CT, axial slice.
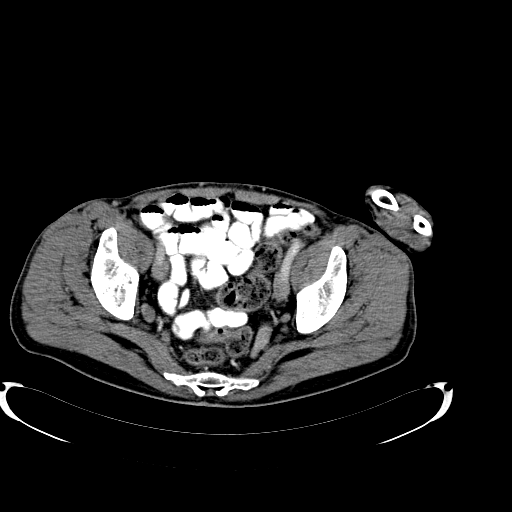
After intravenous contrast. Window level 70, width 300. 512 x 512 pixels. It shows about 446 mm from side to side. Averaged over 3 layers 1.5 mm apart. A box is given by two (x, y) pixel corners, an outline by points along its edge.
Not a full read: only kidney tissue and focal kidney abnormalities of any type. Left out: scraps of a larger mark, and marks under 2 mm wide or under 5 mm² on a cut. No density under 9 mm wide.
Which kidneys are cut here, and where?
No kidney is on this slice, which lies about 12 cm below the level of the kidneys.
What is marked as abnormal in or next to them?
None.